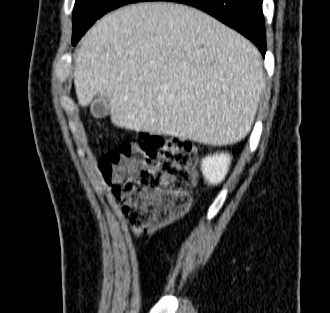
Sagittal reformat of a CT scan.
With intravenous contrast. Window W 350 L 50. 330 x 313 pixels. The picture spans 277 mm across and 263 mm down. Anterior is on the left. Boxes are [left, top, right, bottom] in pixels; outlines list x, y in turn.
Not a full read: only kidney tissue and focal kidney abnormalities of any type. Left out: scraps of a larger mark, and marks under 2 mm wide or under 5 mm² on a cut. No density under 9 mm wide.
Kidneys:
Right kidney tissue: outline [219, 154, 230, 156, 229, 166, 226, 169, 223, 180, 219, 184, 208, 184, 205, 180, 203, 173, 201, 171, 201, 161, 208, 155, 218, 155].
No focal abnormality is marked in the right kidney on this image.